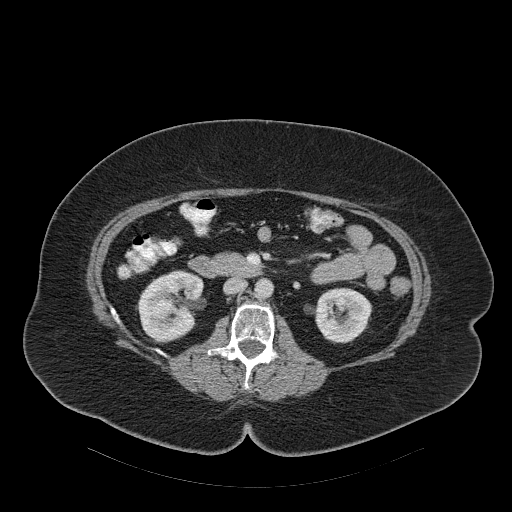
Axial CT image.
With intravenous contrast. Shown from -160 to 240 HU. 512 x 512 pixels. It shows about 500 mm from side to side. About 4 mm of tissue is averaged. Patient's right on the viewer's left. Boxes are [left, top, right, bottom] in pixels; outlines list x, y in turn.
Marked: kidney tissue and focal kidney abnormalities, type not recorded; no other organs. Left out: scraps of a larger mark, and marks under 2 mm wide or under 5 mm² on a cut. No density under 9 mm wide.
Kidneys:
Right kidney tissue: outline [175, 272, 184, 272, 195, 275, 203, 282, 203, 289, 201, 295, 197, 299, 189, 299, 188, 294, 187, 293, 185, 295, 185, 290, 183, 288, 180, 289, 178, 293, 172, 292, 170, 294, 171, 297, 166, 298, 171, 299, 173, 306, 178, 310, 185, 309, 186, 311, 188, 303, 188, 311, 193, 319, 193, 325, 189, 330, 182, 335, 170, 340, 161, 341, 153, 338, 143, 329, 140, 313, 138, 310, 139, 299, 141, 299, 143, 292, 153, 282, 159, 279, 159, 277, 165, 274]; the slice crosses its mid portion. Left kidney tissue: outline [340, 288, 347, 288, 360, 294, 368, 301, 371, 306, 371, 316, 367, 323, 366, 329, 352, 340, 346, 342, 336, 342, 328, 339, 317, 326, 316, 322, 316, 307, 321, 296, 329, 291].
No focal abnormality is recorded in either kidney on this cut.